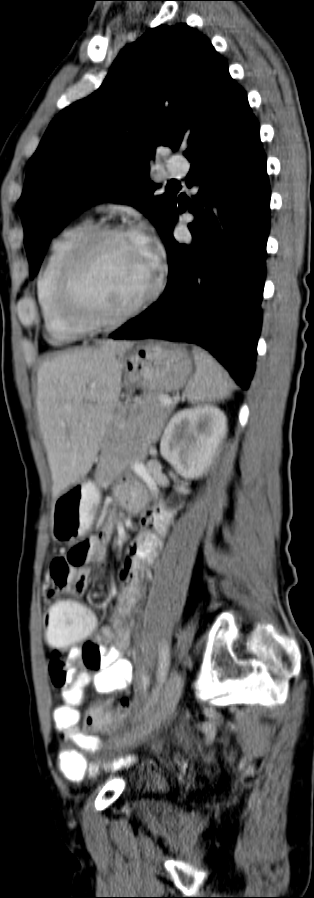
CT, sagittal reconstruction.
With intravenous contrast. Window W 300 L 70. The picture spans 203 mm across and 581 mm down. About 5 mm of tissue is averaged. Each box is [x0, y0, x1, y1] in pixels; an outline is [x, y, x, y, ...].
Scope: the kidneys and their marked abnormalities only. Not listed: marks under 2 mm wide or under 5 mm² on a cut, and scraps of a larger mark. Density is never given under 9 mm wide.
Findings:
The left renal parenchyma is at [158, 405, 229, 482].
No focal abnormality is marked in the left kidney on this image.